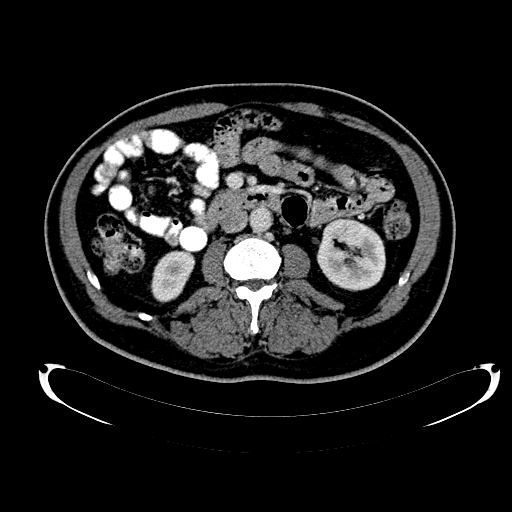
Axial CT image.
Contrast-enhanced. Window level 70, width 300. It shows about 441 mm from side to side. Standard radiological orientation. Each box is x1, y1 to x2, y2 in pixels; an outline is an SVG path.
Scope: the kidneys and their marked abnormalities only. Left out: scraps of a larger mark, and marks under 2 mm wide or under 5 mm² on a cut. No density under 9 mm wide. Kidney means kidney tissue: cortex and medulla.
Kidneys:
The right renal parenchyma is at x1=150 y1=250 x2=197 y2=303, at the level of its lower pole. Left kidney tissue: x1=315 y1=217 x2=388 y2=292, at the level of its interpolar region.
No focal abnormality is marked in either kidney on this image.